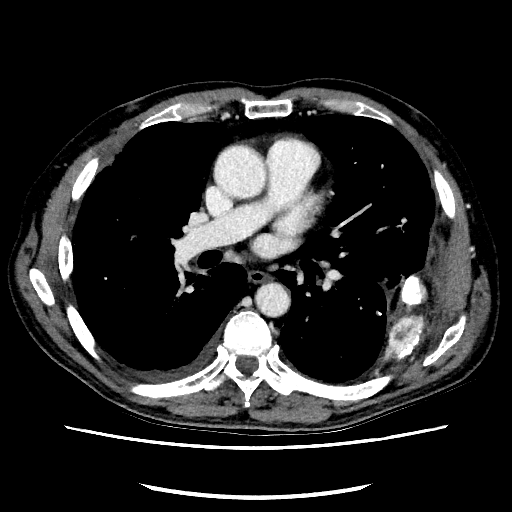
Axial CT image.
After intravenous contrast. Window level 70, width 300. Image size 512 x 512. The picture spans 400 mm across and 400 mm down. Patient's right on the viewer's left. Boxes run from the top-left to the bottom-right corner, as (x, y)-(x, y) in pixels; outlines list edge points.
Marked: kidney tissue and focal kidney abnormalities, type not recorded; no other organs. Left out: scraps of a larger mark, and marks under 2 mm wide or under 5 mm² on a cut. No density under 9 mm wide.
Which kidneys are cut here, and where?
No kidney is on this slice, which lies roughly 12 cm above the level of the kidneys.
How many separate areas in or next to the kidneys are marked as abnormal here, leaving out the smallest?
None.